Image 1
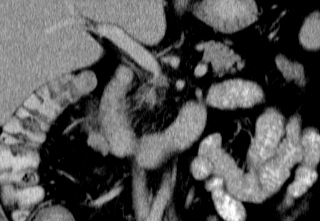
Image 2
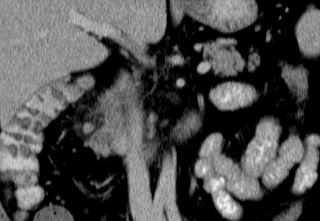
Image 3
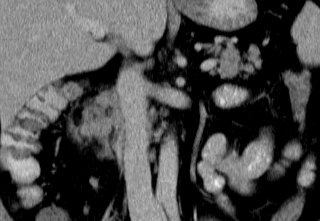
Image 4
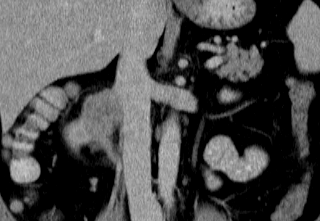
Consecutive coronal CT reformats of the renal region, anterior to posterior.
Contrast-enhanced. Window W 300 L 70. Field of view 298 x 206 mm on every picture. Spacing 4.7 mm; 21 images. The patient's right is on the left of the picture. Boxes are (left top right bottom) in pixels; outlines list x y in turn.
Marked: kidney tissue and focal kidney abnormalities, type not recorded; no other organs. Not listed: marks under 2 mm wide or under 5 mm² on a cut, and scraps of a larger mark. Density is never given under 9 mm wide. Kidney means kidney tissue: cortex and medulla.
The right kidney comes into view on image 3. The right kidney shows a lesion that goes on past image 4.
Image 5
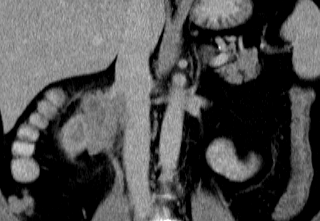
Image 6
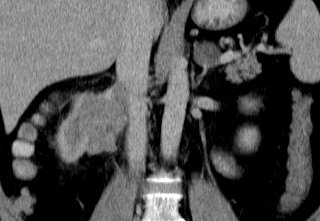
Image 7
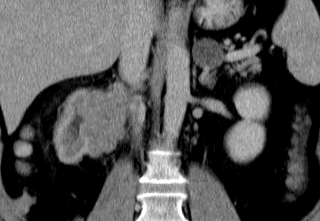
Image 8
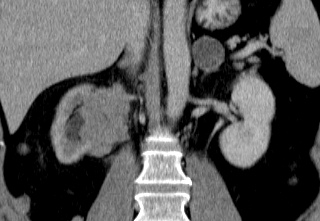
Left kidney: first seen on image 6. Image 7: right kidney outline (81 89 98 93 97 98 94 98 93 101 90 102 92 103 90 107 91 109 87 111 89 113 85 115 90 117 87 121 88 124 86 126 88 127 88 137 85 137 88 138 90 142 90 156 85 155 77 163 65 164 61 162 58 158 55 148 54 135 60 114 67 99 73 92) and left kidney (225 85 272 163). A lesion on the right continues beyond image 8.
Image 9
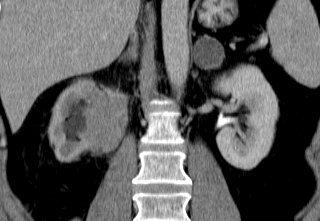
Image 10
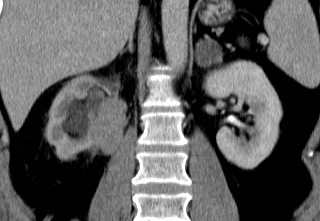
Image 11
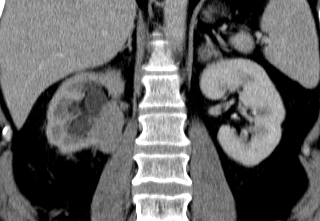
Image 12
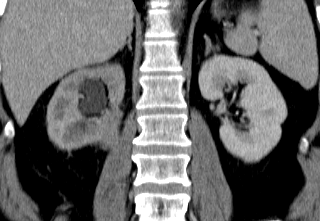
On image 11, left kidney (199 57 286 168). The right kidney has a lesion of 72 by 40 mm, anteromedial part, reaching from the mid portion down to the lower pole, seen from image 2 to 12; on image 8 it is at outline (111 82 120 82 120 84 127 93 127 119 126 127 123 128 124 129 126 129 126 133 124 137 110 152 105 155 94 155 91 153 91 146 89 145 89 140 85 138 88 134 86 121 87 119 90 119 92 117 91 116 86 115 89 107 92 104 90 102 94 100 98 92 102 92 105 87 110 87 116 85); attenuation near 65 HU, similar to the adjacent parenchyma (55 HU).
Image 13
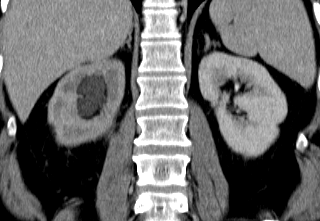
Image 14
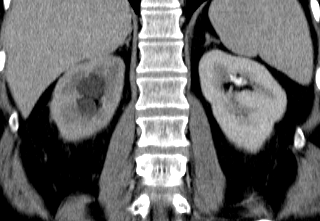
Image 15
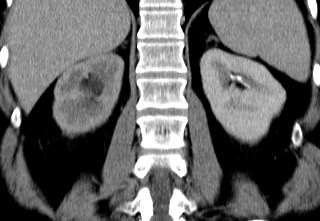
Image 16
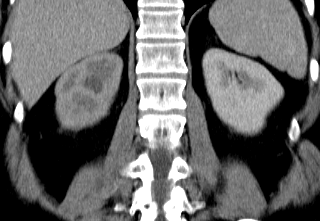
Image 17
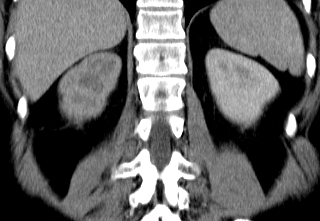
On image 15, right kidney (52 50 126 134) and left kidney (199 46 288 145).
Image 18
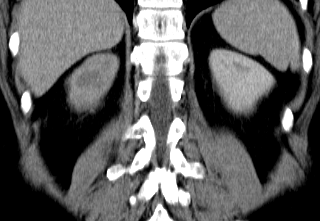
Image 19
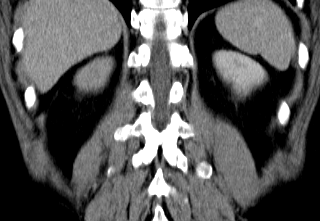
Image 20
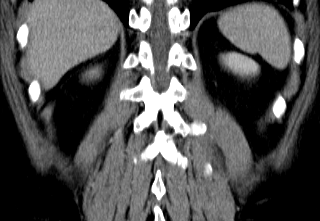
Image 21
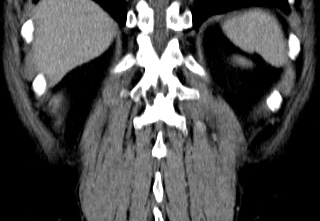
Image 19: right kidney (72 55 115 94) and left kidney (212 48 268 94). Images 18 to 21: no lesion recorded. Left kidney: last seen on image 20. Right kidney: last seen on image 20.
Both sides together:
The right kidney measures about 12.5 cm from pole to pole (tissue volume about 170 mL), with one marked lesion seen on these images.
The left kidney measures about 12.5 cm from pole to pole (tissue volume about 220 mL), with no marked lesions.